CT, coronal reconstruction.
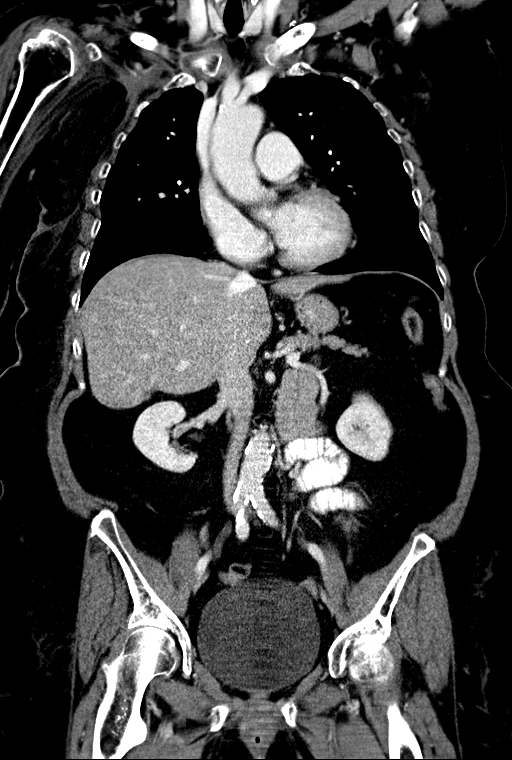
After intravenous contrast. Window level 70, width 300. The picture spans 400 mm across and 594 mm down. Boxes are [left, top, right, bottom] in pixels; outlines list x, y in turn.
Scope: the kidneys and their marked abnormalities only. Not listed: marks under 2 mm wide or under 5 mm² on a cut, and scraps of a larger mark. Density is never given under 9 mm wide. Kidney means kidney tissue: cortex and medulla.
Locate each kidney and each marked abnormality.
Right kidney tissue: outline [162, 401, 172, 401, 180, 404, 185, 409, 185, 415, 182, 418, 169, 423, 165, 429, 165, 432, 170, 446, 177, 452, 192, 455, 195, 459, 193, 465, 183, 473, 173, 472, 162, 468, 147, 457, 139, 449, 133, 440, 133, 431, 138, 418, 141, 414, 150, 406, 160, 403]. Left kidney tissue: outline [359, 395, 365, 395, 371, 398, 383, 410, 392, 427, 392, 436, 390, 438, 388, 450, 383, 459, 379, 461, 366, 460, 354, 452, 350, 451, 343, 445, 336, 433, 337, 421, 352, 403, 353, 400].
No abnormality is recorded in either kidney on this cut.